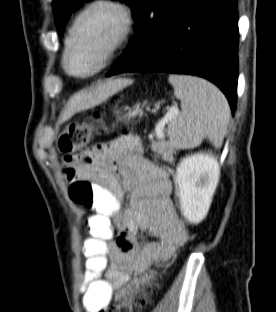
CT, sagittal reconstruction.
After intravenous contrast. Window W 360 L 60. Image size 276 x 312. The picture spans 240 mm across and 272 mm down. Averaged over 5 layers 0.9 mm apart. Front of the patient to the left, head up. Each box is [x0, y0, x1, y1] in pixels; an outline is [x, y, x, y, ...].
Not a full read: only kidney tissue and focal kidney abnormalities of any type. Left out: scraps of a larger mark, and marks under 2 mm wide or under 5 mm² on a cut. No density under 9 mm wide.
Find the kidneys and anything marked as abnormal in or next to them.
Left kidney tissue: [172, 151, 222, 225].
No focal abnormality is marked in the left kidney on this image.